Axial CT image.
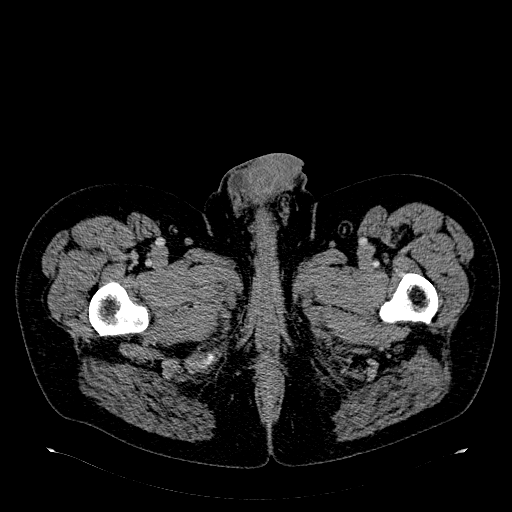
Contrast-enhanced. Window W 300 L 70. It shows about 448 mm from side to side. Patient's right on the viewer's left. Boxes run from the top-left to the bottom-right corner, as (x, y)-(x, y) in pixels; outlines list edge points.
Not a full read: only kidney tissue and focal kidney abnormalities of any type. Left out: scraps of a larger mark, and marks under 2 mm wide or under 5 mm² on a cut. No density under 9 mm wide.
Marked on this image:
The slice lies below the level of the kidneys, by roughly 29 cm; no kidney tissue is cut.